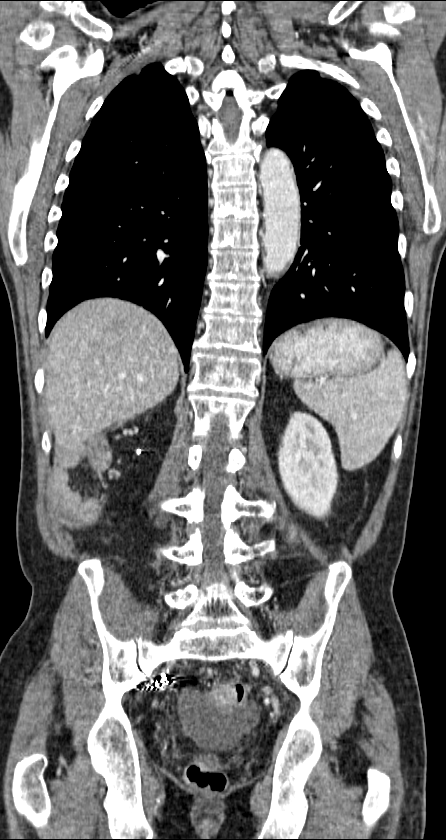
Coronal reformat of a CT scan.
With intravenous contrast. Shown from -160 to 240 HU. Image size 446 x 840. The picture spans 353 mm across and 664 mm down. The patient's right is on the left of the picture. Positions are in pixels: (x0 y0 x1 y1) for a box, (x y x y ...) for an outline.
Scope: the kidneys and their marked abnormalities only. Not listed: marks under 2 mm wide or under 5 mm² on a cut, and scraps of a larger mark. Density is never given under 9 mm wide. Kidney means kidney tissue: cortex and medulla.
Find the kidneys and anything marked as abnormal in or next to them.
No right kidney on this image. Left kidney tissue: outline (296 413 311 415 319 421 327 432 327 435 331 442 332 454 337 468 337 489 332 500 331 508 323 516 316 516 312 512 308 512 305 508 302 508 290 495 281 477 280 449 283 444 285 432 290 422 290 419).
No abnormality is recorded in the left kidney on this cut.